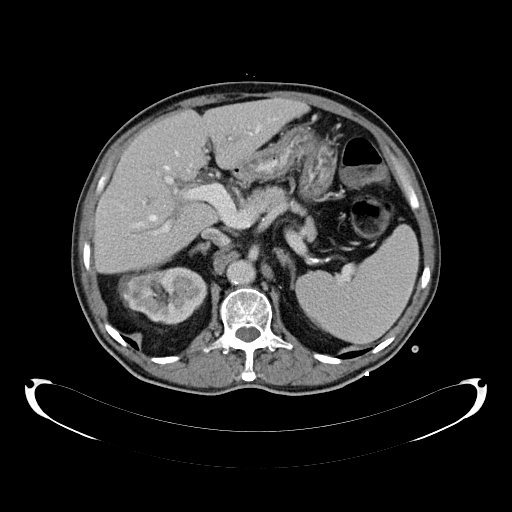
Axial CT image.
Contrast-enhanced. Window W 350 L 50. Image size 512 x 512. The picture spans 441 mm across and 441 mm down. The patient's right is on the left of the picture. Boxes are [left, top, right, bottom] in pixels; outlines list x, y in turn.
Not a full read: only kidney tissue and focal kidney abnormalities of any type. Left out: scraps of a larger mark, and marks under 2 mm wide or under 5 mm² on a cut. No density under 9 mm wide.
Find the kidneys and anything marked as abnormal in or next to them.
Right kidney tissue: outline [173, 268, 187, 268, 193, 272, 198, 273, 204, 279, 207, 285, 207, 294, 200, 308, 190, 317, 181, 322, 172, 324, 166, 324, 158, 320, 151, 321, 145, 314, 141, 312, 135, 312, 130, 307, 130, 303, 124, 297, 127, 292, 132, 293, 132, 297, 129, 298, 133, 299, 137, 298, 141, 295, 141, 294, 137, 290, 131, 291, 131, 289, 128, 287, 128, 283, 132, 280, 135, 274, 151, 274]. No left kidney on this image.
| Finding | Site and notes | Size | Density | Location |
|---|---|---|---|---|
| focal lesion, right kidney | lateral part | 30 x 14 mm | average density 25 HU, hypodense to the adjacent parenchyma (90 HU) | outline [127, 274, 133, 274, 135, 276, 128, 284, 130, 291, 131, 288, 131, 293, 128, 291, 127, 294, 123, 296, 130, 302, 130, 306, 125, 308, 123, 306, 123, 303, 118, 294, 117, 284, 120, 278] |
| focal lesion, right kidney | - | 9 x 8 mm | - | [131, 289, 142, 300] |